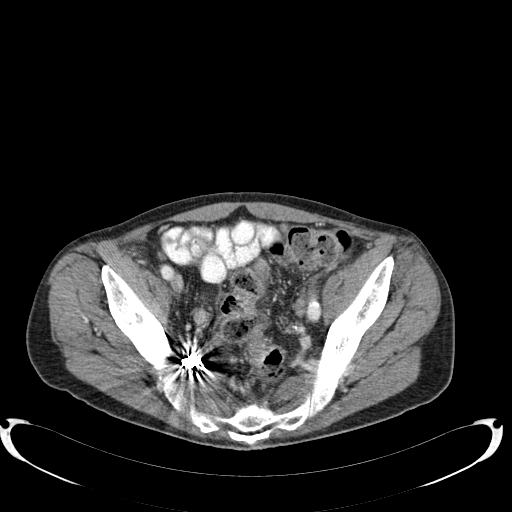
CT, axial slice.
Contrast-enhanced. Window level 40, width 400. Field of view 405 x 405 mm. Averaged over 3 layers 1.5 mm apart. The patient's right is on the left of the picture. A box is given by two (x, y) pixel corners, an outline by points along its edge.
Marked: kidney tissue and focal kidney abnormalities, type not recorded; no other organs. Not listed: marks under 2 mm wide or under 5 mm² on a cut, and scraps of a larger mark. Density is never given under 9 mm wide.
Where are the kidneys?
This slice is roughly 10 cm below the level of the kidney and shows no kidney.
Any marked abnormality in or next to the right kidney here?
No.
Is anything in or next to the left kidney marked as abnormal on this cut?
No.